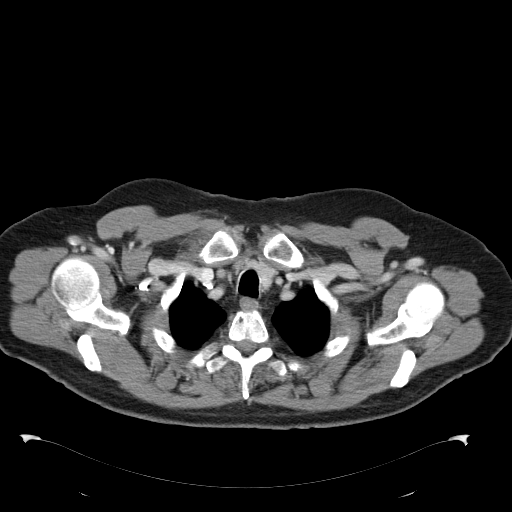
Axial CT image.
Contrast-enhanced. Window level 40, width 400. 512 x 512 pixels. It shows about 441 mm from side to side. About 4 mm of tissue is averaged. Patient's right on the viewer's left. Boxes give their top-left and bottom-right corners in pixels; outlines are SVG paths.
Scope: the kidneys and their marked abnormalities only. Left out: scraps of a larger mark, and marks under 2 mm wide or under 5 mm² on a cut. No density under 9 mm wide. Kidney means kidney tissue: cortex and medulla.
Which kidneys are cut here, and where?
This slice is about 22 cm above the level of the kidneys and shows no kidney.
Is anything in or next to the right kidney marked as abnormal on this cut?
No.
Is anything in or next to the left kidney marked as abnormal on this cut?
No.